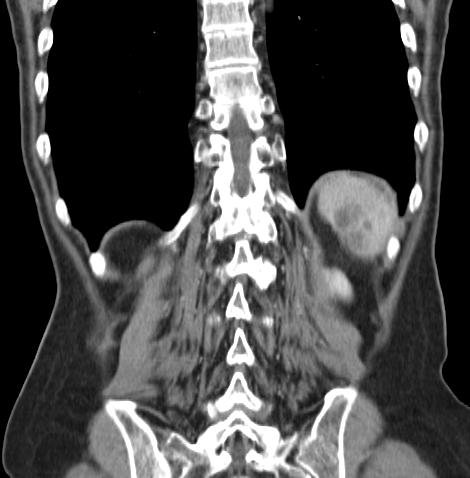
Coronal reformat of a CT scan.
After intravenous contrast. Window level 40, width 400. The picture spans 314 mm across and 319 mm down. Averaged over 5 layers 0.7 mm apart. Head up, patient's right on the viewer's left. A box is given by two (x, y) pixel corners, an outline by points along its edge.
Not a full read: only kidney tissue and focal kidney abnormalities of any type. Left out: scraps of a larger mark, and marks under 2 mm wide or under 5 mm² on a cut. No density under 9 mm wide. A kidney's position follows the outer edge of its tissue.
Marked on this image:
Right kidney tissue: (137, 258)-(154, 274). Left kidney tissue: outline (335, 270) (340, 270) (350, 283) (351, 296) (348, 300) (338, 297) (336, 294) (333, 282) (333, 273).
No focal abnormality is marked in either kidney on this image.